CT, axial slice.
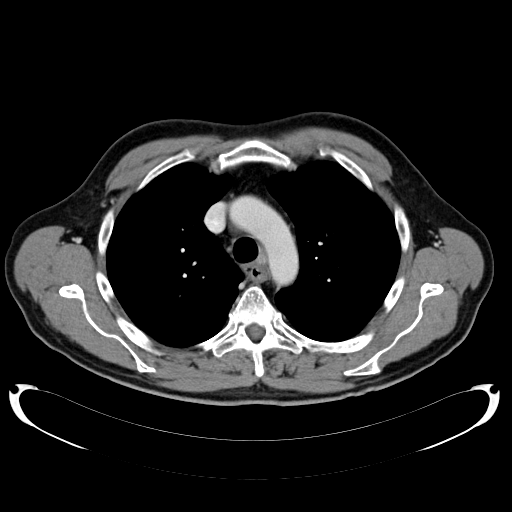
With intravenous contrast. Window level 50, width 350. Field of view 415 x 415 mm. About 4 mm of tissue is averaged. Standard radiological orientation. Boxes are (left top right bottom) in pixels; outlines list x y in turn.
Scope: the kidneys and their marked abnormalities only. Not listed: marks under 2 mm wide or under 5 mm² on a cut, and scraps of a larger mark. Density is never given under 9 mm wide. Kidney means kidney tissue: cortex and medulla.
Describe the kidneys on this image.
No kidney is on this slice, which lies roughly 18 cm above the level of the kidneys.